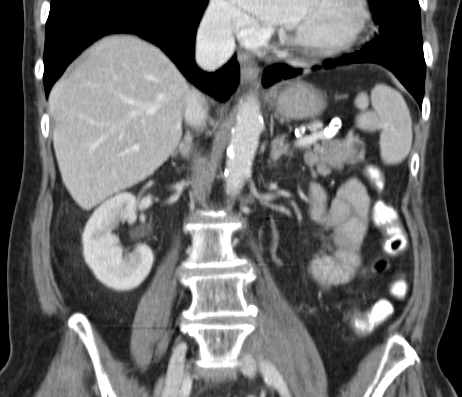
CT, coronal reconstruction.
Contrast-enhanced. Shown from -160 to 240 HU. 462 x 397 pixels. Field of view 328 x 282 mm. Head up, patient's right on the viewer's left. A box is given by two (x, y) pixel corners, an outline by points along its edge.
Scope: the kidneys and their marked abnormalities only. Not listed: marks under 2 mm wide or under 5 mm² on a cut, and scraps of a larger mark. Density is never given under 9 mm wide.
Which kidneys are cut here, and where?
The right renal parenchyma is at (81, 190)-(156, 292). The left kidney is not seen on this cut.
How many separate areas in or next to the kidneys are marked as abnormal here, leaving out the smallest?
None.
No focal abnormality is marked in the right kidney on this image.